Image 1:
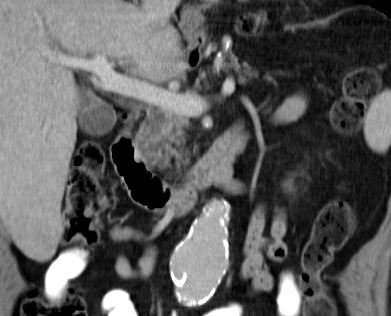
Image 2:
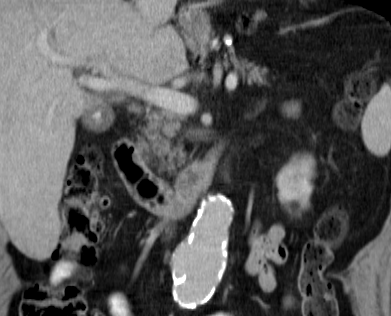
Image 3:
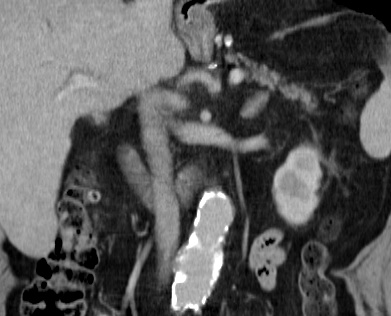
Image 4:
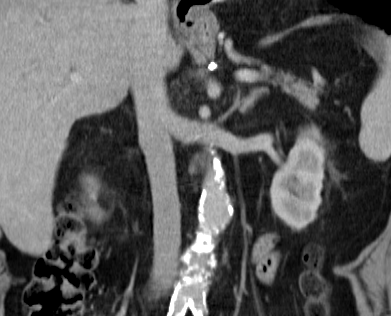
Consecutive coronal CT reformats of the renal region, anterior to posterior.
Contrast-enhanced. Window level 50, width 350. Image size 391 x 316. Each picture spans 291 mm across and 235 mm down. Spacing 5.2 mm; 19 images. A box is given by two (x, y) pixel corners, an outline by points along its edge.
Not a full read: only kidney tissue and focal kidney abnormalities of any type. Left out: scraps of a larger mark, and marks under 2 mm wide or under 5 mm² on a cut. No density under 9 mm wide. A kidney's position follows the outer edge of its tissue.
The left kidney comes into view on image 2. The right kidney comes into view on image 4. On image 3, left kidney (271, 144)-(324, 226).
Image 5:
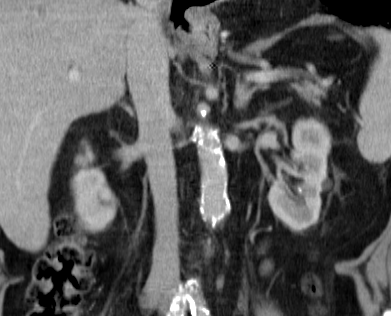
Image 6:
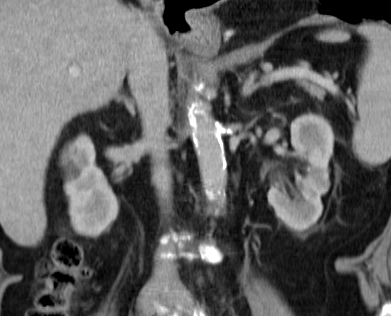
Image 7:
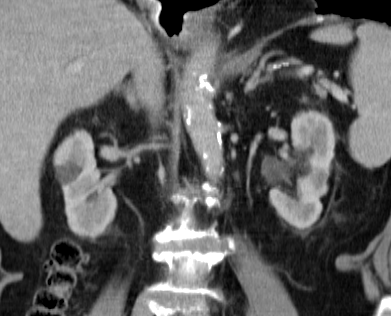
On image 6, right kidney outline (79, 133) (86, 134) (91, 140) (95, 152) (95, 164) (105, 175) (109, 185) (116, 195) (118, 202) (116, 217) (108, 228) (97, 237) (81, 235) (74, 229) (71, 222) (71, 214) (69, 210) (69, 199) (64, 190) (64, 184) (75, 179) (80, 173) (80, 171) (71, 163) (64, 164) (63, 157) (65, 153) (65, 148) (74, 141) (77, 134) and left kidney (265, 112)-(337, 234). Abnormality of the left kidney, anterolateral lower pole, 10 x 8 mm, seen on image 5, (320, 177)-(333, 192). The right kidney shows an abnormality that goes on past image 7.
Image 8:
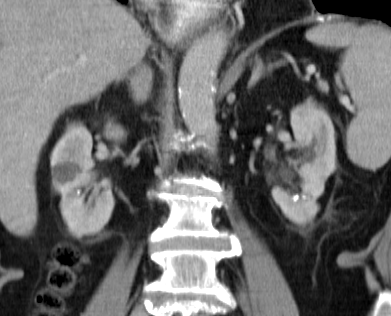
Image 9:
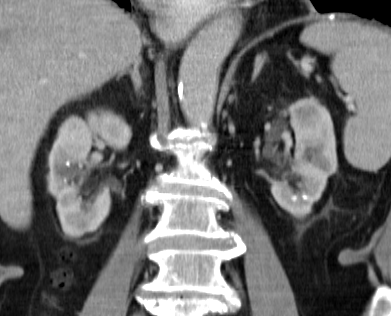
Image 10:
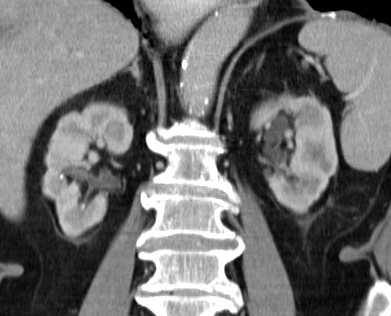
On image 9, right kidney (45, 109)-(133, 239) and left kidney (269, 97)-(340, 221). Abnormality of the right kidney, anterior part, at the junction of the lower pole and mid portion, 20 x 15 mm, seen from image 6 to 9; on image 7 it is at (55, 162)-(83, 185); attenuation near 20 HU, lower than the kidney tissue beside it (about 95 HU).
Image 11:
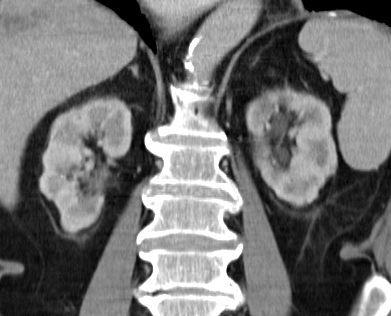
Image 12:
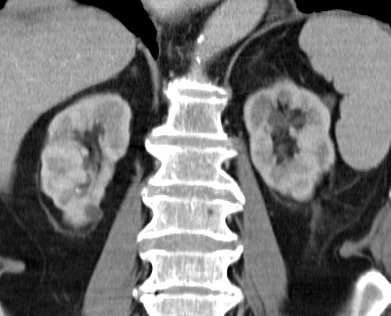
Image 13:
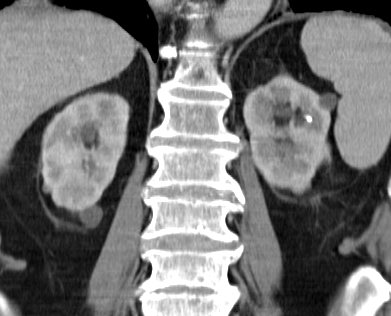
On image 11, right kidney (37, 96)-(134, 235) and left kidney (244, 87)-(339, 209). Abnormality of the left kidney, posterior lower pole, 7 x 6 mm, seen on image 11, (300, 199)-(311, 209). The left kidney has an abnormality of 7 x 5 mm, medial part, at the junction of the mid portion and upper pole, on image 11 at (245, 132)-(254, 144). The left kidney has an abnormality of 8 x 6 mm, posterolateral mid portion, seen on image 12, (327, 166)-(336, 173). The right kidney shows an abnormality that goes on past image 13. Another abnormality on the left continues beyond image 13.
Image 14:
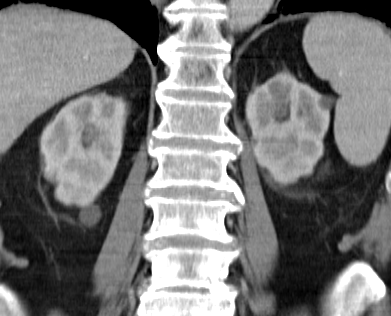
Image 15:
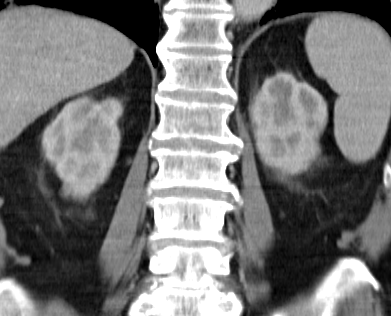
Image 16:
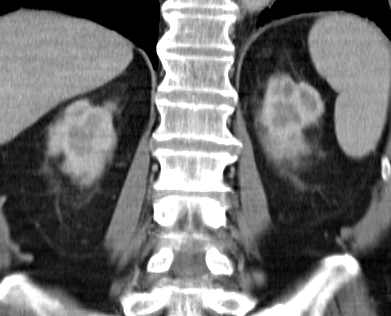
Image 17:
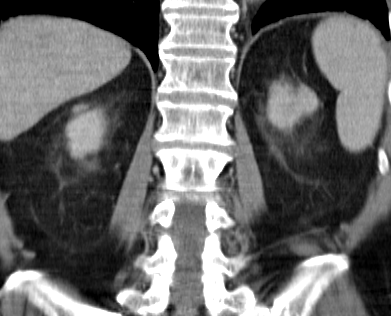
Image 16: right kidney (45, 97)-(118, 189) and left kidney (258, 73)-(325, 161). 14 x 11 mm abnormality of the left kidney, lateral upper pole, on images 12 to 14, widest on image 13 at (318, 92)-(336, 112); mean about 15 HU, darker than the nearby kidney tissue (about 105 HU). The left kidney has an abnormality of 5 x 5 mm, posteromedial part, at the junction of the mid portion and upper pole, on image 14 at (251, 138)-(258, 146). The right kidney has an abnormality of 18 x 16 mm, posterior lower pole, on images 12 to 15, widest on image 13 at (78, 205)-(103, 229); average density 20 HU, near water density. Left kidney: last seen on image 17.
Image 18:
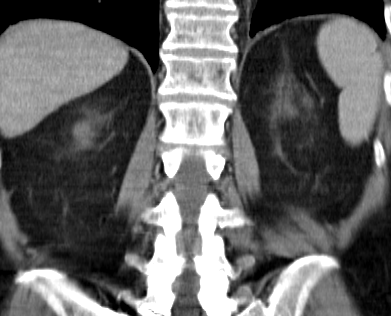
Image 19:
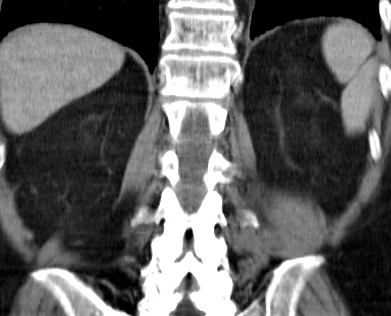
No abnormality is marked on images 18 to 19. The right kidney ends on image 18.
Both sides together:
Right kidney: about 11.5 cm long, about 190 mL of kidney tissue, two marked abnormalities.
The left kidney measures about 13 cm from pole to pole (tissue volume about 210 mL), with six marked abnormalities.